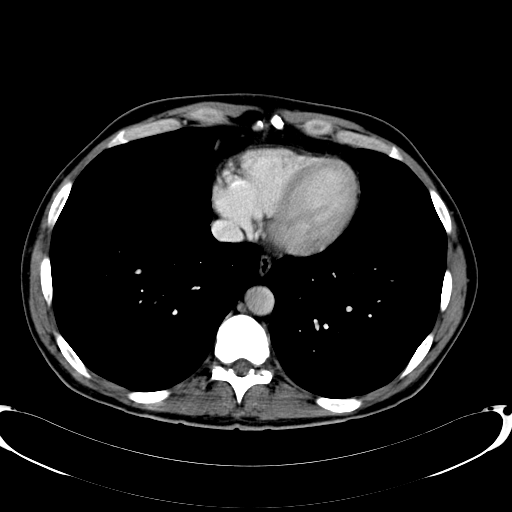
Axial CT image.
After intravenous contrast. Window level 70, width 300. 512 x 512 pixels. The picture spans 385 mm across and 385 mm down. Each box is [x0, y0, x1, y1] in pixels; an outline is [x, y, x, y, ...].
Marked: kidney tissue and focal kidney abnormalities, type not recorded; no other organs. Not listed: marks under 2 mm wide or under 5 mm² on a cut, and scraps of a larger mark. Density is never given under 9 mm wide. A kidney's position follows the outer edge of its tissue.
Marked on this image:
No kidney is on this slice, which lies roughly 8 cm above the level of the kidneys.